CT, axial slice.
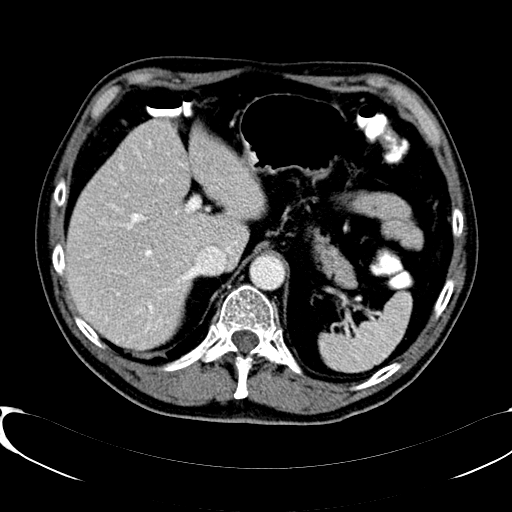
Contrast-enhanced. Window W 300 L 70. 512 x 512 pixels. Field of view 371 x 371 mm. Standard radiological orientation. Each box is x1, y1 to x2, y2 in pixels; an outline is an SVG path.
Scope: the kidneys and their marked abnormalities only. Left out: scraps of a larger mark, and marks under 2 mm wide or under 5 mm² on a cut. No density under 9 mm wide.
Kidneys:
No kidney is on this slice, which lies less than 3 cm above the level of the kidneys.